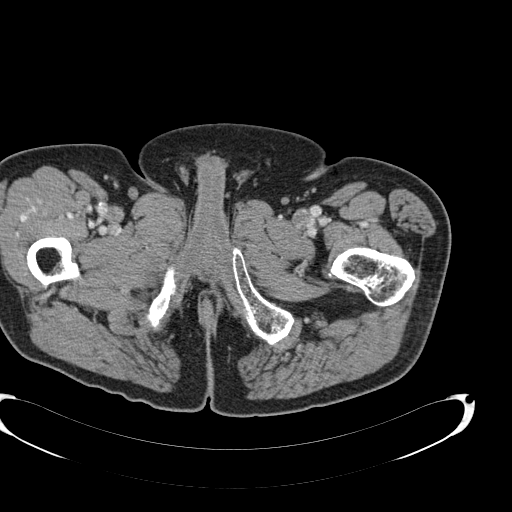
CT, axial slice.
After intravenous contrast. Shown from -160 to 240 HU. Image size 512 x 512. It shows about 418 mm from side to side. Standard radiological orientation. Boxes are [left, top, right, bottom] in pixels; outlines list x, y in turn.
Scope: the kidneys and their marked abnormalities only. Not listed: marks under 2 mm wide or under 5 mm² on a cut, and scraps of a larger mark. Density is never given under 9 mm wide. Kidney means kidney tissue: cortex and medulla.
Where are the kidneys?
No kidney is on this slice, which lies roughly 21 cm below the level of the kidneys.
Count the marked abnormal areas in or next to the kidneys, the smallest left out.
None.